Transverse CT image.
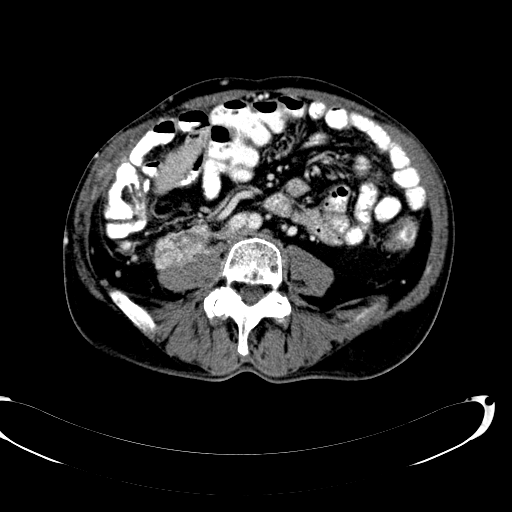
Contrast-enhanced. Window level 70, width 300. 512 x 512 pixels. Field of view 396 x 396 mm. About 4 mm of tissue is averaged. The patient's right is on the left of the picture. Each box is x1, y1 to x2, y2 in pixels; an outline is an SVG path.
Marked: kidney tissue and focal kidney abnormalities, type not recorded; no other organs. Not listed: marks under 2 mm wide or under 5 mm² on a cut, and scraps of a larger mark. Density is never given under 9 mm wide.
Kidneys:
This slice is less than 3 cm below the level of the kidney and shows no kidney.